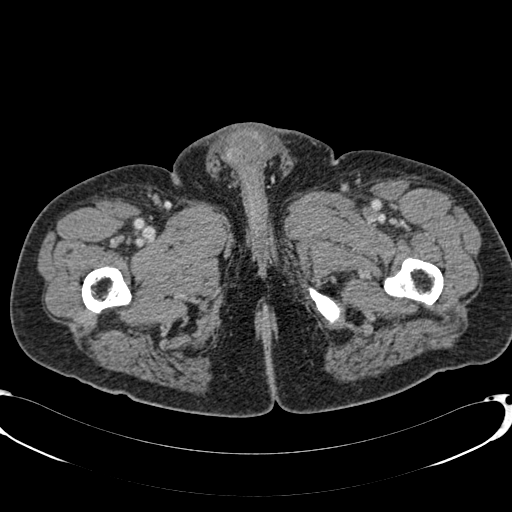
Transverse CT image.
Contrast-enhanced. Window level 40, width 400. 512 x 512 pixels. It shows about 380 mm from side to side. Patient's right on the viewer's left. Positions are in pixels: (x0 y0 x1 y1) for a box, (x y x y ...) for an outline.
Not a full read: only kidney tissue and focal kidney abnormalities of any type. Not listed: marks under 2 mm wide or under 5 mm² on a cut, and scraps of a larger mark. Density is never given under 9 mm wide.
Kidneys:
This slice is roughly 24 cm below the level of the kidneys and shows no kidney.